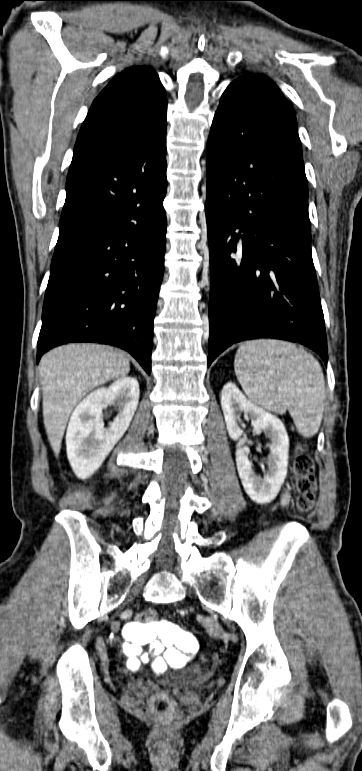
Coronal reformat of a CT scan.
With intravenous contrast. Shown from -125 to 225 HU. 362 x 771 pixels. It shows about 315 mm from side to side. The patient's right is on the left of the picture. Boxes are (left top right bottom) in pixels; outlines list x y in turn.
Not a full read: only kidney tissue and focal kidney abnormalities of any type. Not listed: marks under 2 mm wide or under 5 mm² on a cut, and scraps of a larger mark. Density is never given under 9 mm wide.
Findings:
The right renal parenchyma is at (64 375 142 481). Left kidney (219 379 292 507).
No focal abnormality is recorded in either kidney on this cut.